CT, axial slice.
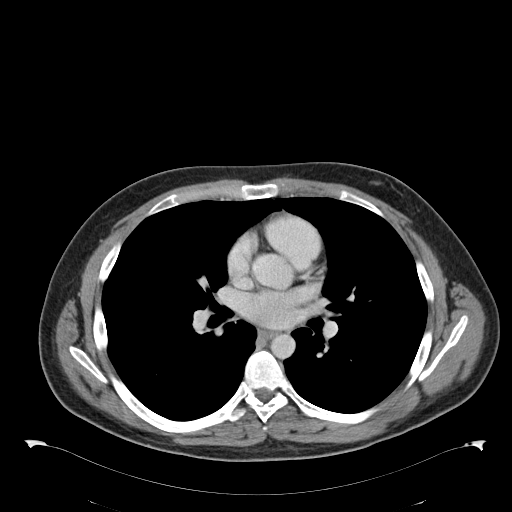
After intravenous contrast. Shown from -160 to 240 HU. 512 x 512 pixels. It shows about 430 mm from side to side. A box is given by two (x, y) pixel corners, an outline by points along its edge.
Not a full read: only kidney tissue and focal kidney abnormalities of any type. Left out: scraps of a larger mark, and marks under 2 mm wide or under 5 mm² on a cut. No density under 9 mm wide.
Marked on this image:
This slice is about 14 cm above the level of the kidneys and shows no kidney.